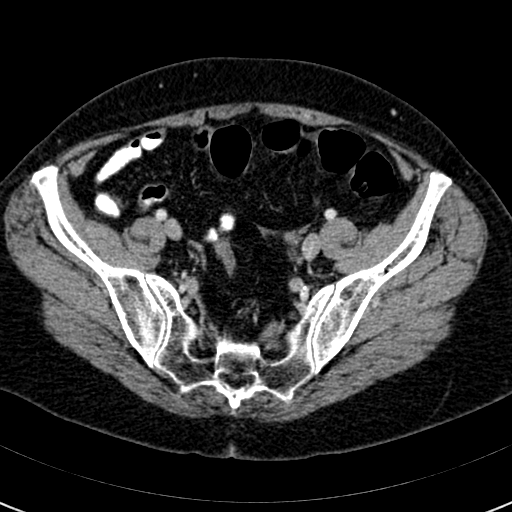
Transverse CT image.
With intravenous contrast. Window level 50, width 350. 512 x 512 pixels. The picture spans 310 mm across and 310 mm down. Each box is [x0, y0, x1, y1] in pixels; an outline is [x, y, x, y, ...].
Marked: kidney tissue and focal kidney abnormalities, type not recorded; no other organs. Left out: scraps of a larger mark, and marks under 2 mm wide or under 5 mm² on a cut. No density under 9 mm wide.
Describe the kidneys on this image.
This slice is roughly 13 cm below the level of the kidneys and shows no kidney.